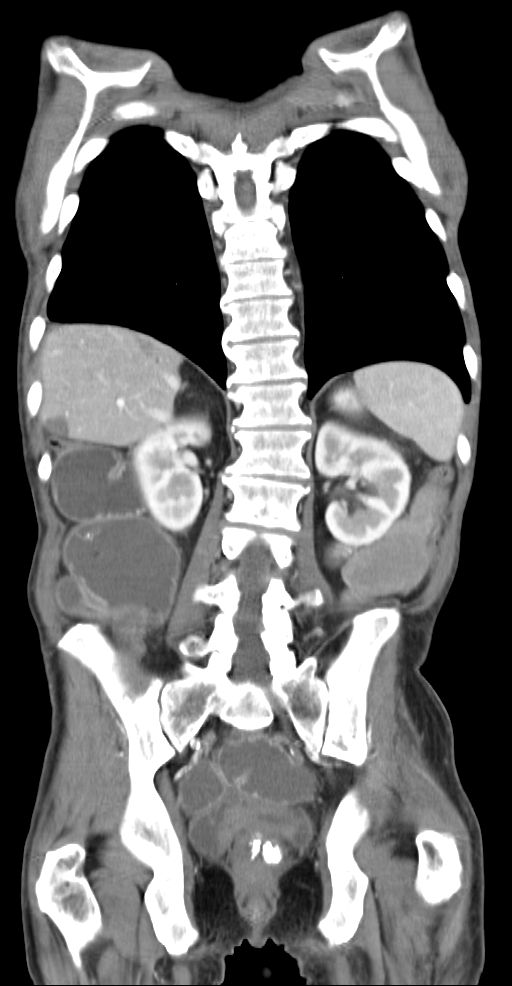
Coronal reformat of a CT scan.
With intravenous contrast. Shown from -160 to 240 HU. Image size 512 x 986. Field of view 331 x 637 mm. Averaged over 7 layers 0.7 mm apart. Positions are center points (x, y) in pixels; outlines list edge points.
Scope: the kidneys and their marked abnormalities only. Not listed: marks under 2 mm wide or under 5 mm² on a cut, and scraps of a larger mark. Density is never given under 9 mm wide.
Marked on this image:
Right kidney tissue: outline (178, 422) (194, 422) (196, 424) (200, 424) (207, 428) (207, 433) (209, 438) (199, 444) (186, 443) (177, 448) (177, 452) (181, 462) (191, 471) (198, 475) (198, 478) (203, 488) (203, 498) (195, 520) (182, 529) (170, 529) (156, 519) (153, 515) (152, 509) (144, 489) (144, 482) (139, 471) (137, 451) (150, 437). Left kidney tissue: outline (326, 424) (333, 424) (338, 427) (345, 428) (366, 439) (373, 439) (384, 444) (394, 451) (403, 461) (410, 475) (409, 494) (406, 505) (389, 529) (372, 543) (366, 545) (353, 545) (344, 543) (336, 538) (330, 531) (326, 522) (327, 509) (331, 504) (336, 503) (344, 506) (350, 515) (353, 515) (355, 511) (362, 510) (367, 505) (371, 497) (378, 490) (375, 487) (369, 485) (358, 475) (355, 470) (346, 471) (342, 475) (335, 477) (326, 477) (320, 472) (316, 465) (315, 451) (318, 435) (322, 427).
No focal abnormality is recorded in either kidney on this cut.